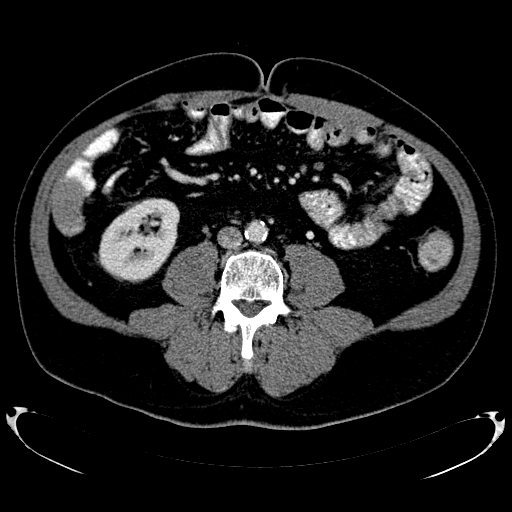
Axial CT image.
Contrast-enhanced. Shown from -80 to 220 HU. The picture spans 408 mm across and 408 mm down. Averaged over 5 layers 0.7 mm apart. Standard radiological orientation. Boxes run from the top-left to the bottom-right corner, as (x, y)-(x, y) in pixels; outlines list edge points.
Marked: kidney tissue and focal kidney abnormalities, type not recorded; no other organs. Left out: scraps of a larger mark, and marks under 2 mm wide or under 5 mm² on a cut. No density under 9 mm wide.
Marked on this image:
Right kidney tissue: (97, 196)-(182, 283). The left kidney is not seen on this cut.
No focal abnormality is recorded in the right kidney on this cut.